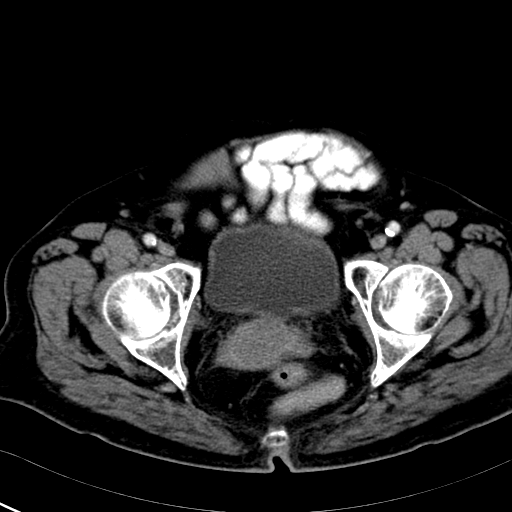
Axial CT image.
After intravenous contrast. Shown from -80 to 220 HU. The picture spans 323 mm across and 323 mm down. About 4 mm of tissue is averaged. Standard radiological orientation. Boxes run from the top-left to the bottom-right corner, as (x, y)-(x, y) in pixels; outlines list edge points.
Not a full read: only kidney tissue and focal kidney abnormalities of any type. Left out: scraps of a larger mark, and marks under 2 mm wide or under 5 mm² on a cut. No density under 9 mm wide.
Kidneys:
The slice lies below the level of the kidneys, by roughly 15 cm; no kidney tissue is cut.